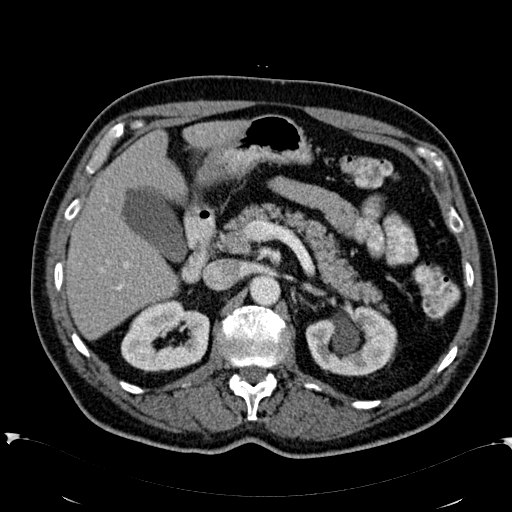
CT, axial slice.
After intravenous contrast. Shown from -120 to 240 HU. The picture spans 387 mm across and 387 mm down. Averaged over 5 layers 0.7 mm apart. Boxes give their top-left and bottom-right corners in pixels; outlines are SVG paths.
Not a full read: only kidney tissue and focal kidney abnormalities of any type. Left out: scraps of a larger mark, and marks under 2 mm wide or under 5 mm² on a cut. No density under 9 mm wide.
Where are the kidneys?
Right kidney x1=119 y1=299 x2=212 y2=374. Left kidney x1=305 y1=305 x2=398 y2=378.
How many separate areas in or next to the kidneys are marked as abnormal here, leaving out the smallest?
None.
No focal lesion is recorded in either kidney on this cut.